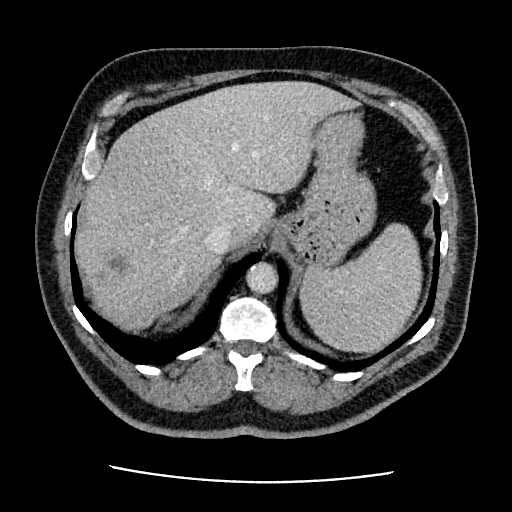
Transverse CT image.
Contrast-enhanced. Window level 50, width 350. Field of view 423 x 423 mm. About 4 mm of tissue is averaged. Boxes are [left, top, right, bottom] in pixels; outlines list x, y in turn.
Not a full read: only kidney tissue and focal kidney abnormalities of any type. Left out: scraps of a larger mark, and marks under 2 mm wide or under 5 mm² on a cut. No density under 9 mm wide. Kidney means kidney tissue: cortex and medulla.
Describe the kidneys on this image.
No kidney is on this slice, which lies less than 3 cm above the level of the kidneys.